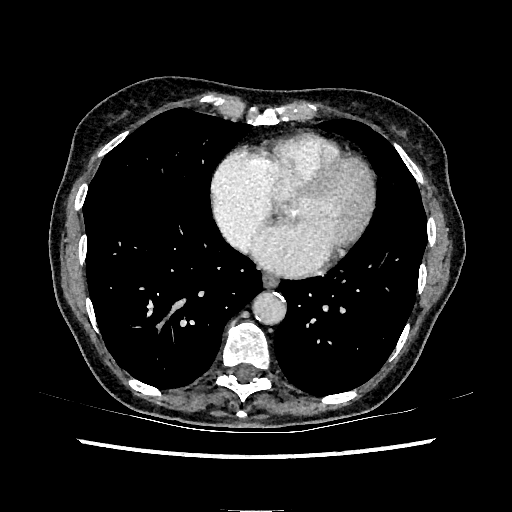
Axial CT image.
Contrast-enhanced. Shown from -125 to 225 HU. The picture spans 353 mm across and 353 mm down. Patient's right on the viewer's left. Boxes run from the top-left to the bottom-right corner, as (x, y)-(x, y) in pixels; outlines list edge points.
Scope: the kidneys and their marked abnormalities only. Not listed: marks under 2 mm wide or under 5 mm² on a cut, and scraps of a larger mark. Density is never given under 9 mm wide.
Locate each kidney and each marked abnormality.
This slice is roughly 8 cm above the level of the kidneys and shows no kidney.